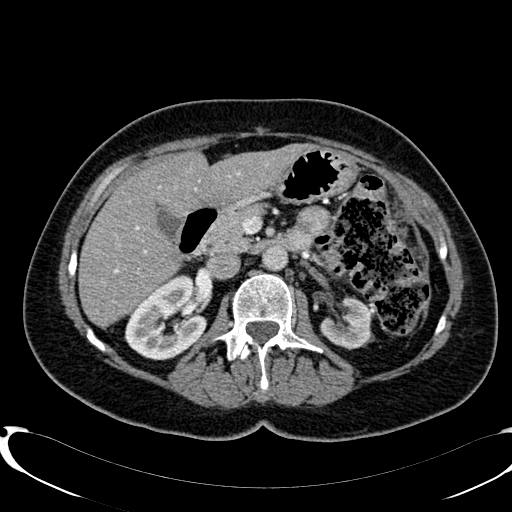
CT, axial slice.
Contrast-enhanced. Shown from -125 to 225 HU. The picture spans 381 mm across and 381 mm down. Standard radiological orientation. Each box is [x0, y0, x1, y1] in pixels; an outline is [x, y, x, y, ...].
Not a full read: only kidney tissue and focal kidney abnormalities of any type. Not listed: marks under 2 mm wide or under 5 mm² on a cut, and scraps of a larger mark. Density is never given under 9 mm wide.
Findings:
Right kidney tissue: [123, 275, 208, 361]. Left kidney tissue: [319, 295, 374, 351], cut through its mid portion.
No focal abnormality is recorded in either kidney on this cut.